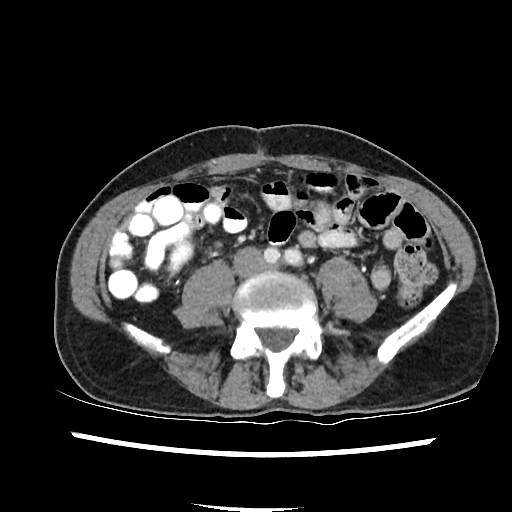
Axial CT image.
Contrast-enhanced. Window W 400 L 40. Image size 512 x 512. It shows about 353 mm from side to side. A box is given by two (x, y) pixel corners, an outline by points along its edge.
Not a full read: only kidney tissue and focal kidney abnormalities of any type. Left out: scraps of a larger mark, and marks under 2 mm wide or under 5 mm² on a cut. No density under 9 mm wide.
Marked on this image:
The slice lies below the level of the kidneys, by about 4 cm; no kidney tissue is cut.